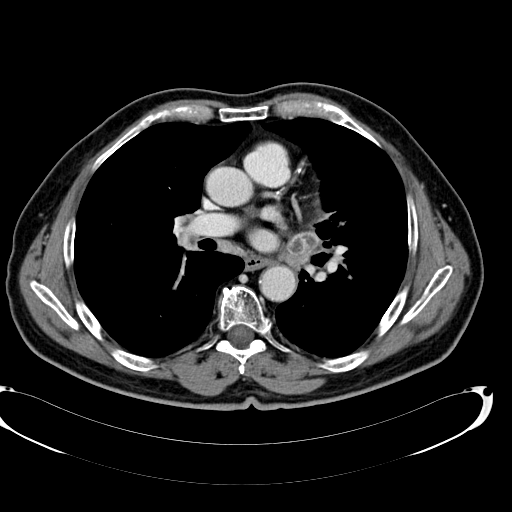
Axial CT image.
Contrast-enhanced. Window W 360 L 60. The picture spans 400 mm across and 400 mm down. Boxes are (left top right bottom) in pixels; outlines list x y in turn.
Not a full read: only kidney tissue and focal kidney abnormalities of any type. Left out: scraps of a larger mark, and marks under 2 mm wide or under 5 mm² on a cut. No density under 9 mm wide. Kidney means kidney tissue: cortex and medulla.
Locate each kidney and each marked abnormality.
This slice is about 15 cm above the level of the kidney and shows no kidney.